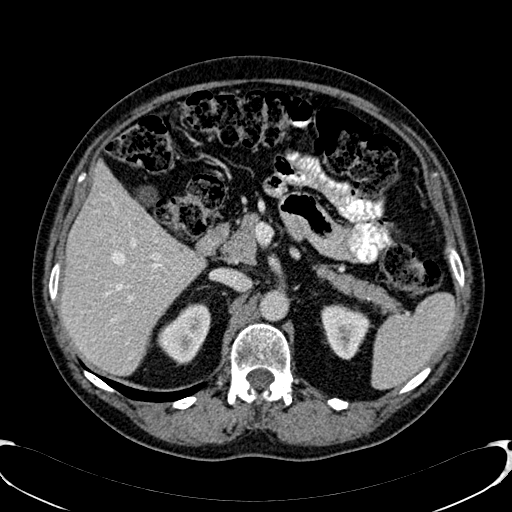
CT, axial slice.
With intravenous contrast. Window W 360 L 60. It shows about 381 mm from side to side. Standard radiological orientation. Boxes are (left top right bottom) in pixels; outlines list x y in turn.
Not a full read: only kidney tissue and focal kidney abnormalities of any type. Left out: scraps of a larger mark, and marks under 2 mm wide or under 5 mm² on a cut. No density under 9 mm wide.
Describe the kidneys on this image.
Right kidney tissue: (158 303 212 363), cut through its upper third. Left kidney (321 304 370 361), cut through its upper third.
No focal lesion is recorded in either kidney on this cut.